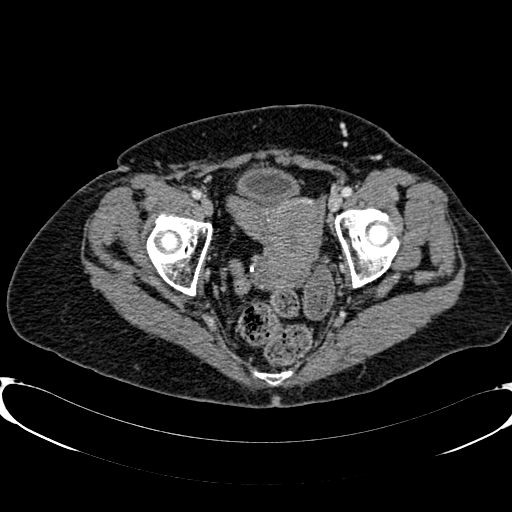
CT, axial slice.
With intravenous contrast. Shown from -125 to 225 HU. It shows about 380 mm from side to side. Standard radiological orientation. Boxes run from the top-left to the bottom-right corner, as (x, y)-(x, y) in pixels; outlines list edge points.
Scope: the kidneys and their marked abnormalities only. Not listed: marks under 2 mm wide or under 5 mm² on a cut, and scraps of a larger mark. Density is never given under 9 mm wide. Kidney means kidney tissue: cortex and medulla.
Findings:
This slice is about 14 cm below the level of the kidneys and shows no kidney.